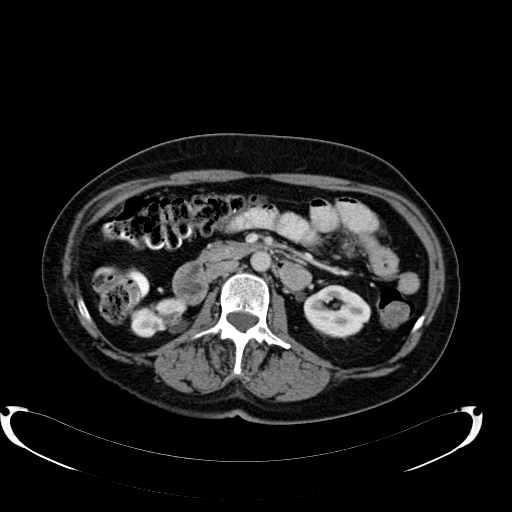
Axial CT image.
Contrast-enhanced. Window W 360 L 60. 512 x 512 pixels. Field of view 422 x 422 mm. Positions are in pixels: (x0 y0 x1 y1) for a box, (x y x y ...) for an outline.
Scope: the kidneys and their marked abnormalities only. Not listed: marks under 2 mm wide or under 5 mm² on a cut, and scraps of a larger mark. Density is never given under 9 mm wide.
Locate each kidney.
Right kidney tissue: outline (171 298 175 298 176 300 186 301 186 311 182 314 166 315 163 318 166 325 165 330 155 332 152 336 138 336 133 331 133 313 138 309 156 306 159 302 163 300 170 300), at the level of its lower pole. Left kidney tissue: outline (329 285 343 286 344 288 362 297 368 303 370 307 370 318 357 334 347 337 330 336 315 329 308 322 306 315 304 314 304 303 306 302 307 298 317 294 319 291 321 291 326 286).
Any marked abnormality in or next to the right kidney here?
No. No focal abnormality is marked in the right kidney on this image.
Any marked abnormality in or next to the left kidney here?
No. No focal abnormality is recorded in the left kidney on this cut.